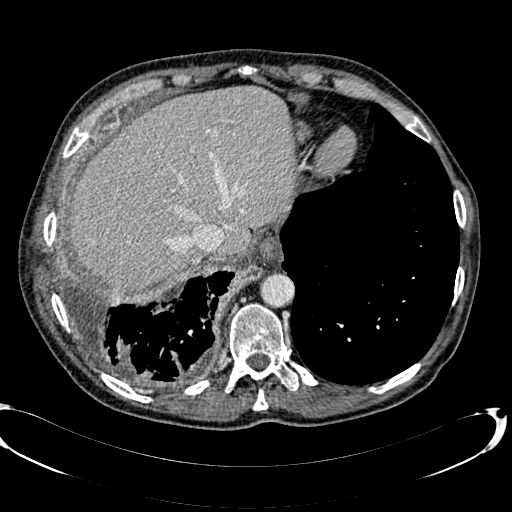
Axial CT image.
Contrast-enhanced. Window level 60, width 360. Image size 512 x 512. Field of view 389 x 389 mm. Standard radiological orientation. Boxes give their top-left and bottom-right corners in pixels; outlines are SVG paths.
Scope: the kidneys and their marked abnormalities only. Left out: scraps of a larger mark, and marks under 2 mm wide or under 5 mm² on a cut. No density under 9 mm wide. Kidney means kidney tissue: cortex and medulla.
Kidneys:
The slice lies above the level of the kidney, by roughly 4 cm; no kidney tissue is cut.